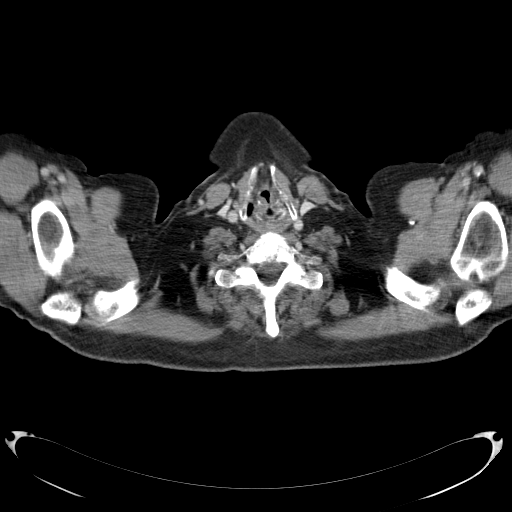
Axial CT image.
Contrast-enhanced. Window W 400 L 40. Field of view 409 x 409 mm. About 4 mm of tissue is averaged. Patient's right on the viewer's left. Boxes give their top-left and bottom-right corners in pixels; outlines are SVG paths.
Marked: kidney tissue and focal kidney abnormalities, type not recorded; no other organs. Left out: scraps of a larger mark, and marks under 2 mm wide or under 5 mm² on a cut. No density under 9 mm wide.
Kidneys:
The slice lies above the level of the kidneys, by about 27 cm; no kidney tissue is cut.